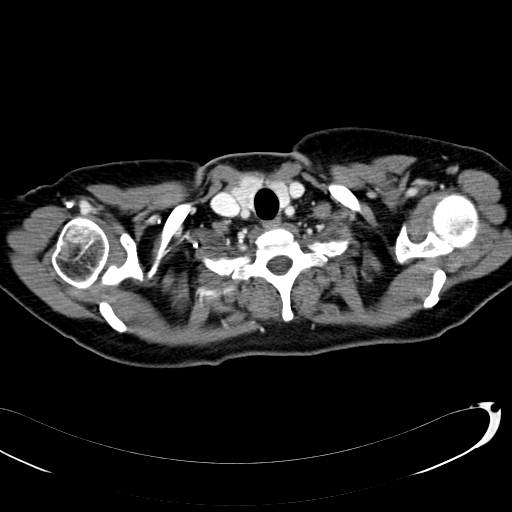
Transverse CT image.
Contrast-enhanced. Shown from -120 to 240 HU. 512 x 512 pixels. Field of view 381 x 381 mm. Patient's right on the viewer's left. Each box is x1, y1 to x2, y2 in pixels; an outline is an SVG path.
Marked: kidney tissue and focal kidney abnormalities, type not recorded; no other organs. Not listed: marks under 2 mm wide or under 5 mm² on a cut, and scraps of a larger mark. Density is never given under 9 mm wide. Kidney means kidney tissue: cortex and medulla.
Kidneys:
No kidney is on this slice, which lies roughly 27 cm above the level of the kidneys.